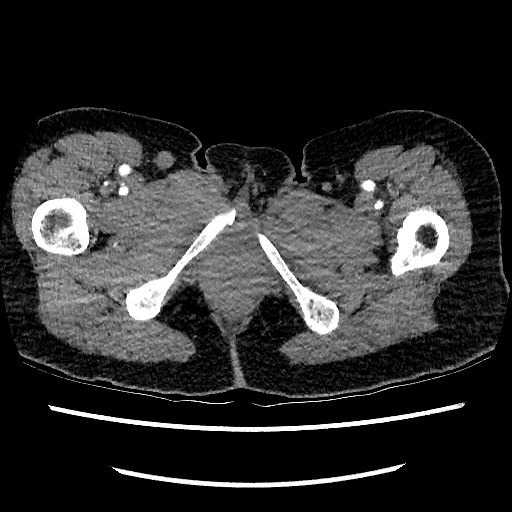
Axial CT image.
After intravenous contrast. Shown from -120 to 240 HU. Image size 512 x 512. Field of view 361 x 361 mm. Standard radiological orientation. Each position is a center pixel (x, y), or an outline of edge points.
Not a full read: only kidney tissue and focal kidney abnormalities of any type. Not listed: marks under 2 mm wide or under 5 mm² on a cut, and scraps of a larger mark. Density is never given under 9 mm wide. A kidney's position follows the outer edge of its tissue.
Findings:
No kidney is on this slice, which lies roughly 19 cm below the level of the kidneys.